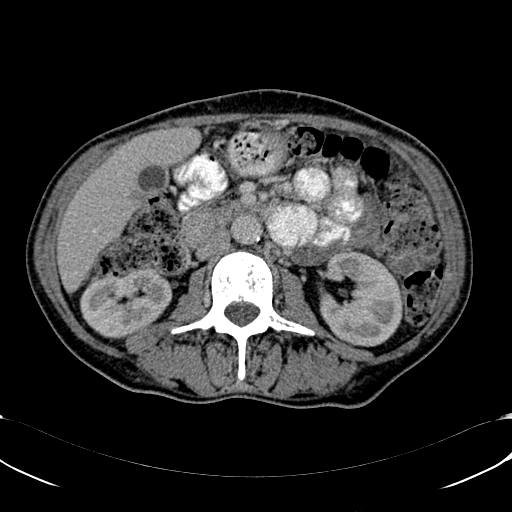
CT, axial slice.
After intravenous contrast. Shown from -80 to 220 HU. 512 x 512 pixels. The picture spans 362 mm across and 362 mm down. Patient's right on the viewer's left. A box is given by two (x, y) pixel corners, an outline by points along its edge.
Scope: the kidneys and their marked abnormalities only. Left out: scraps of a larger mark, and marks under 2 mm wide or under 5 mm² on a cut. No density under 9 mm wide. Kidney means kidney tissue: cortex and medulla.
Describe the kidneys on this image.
Right kidney (78, 268)-(174, 340). Left kidney tissue: (317, 250)-(404, 349).
No focal abnormality is marked in either kidney on this image.